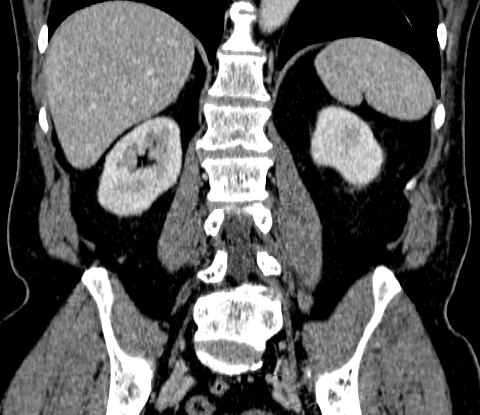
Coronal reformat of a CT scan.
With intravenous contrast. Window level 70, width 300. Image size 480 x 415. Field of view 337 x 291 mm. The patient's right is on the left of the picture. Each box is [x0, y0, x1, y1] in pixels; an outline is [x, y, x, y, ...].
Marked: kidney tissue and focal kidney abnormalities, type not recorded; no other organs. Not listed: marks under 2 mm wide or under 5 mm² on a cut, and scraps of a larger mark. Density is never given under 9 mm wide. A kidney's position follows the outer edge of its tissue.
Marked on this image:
Right kidney tissue: outline [158, 116, 171, 116, 175, 123, 178, 125, 179, 131, 181, 133, 181, 168, 175, 183, 171, 188, 157, 197, 152, 205, 141, 214, 133, 214, 132, 216, 121, 216, 120, 214, 114, 214, 110, 210, 106, 210, 101, 205, 98, 194, 99, 185, 104, 174, 105, 163, 108, 155, 115, 145, 128, 133, 130, 133, 134, 128, 142, 124, 143, 122, 147, 122, 152, 118, 156, 118]. Left kidney tissue: outline [328, 107, 339, 107, 341, 109, 346, 109, 351, 113, 354, 113, 370, 128, 374, 138, 383, 150, 383, 165, 379, 172, 379, 175, 375, 180, 373, 180, 363, 188, 357, 188, 353, 184, 350, 184, 334, 167, 320, 165, 313, 158, 312, 139, 313, 133, 316, 129, 317, 118, 319, 114].
No focal abnormality is marked in either kidney on this image.